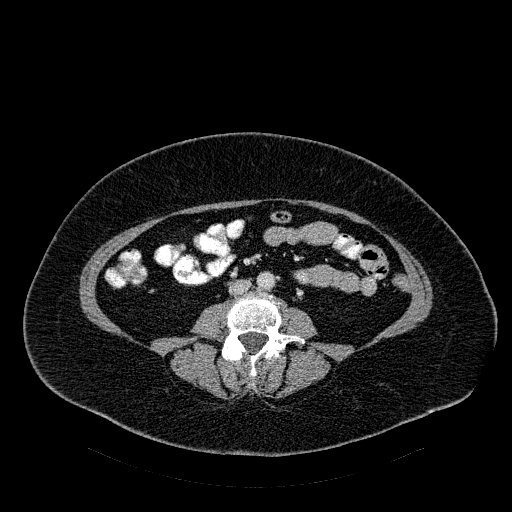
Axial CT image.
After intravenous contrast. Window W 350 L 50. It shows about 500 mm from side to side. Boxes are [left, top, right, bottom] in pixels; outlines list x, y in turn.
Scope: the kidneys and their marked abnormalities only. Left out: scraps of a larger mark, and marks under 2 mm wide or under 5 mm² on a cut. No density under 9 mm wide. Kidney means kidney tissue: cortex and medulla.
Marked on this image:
The slice lies below the level of the kidneys, by less than 3 cm; no kidney tissue is cut.